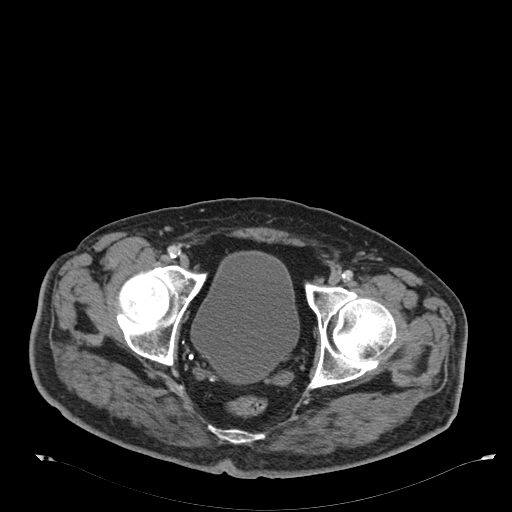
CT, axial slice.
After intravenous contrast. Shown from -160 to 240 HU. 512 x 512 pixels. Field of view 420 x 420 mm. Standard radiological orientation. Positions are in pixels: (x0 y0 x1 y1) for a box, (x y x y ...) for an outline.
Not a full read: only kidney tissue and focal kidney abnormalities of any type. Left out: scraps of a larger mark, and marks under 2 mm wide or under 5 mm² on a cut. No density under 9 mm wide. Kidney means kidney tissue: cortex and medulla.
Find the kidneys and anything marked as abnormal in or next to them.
No kidney is on this slice, which lies roughly 18 cm below the level of the kidneys.